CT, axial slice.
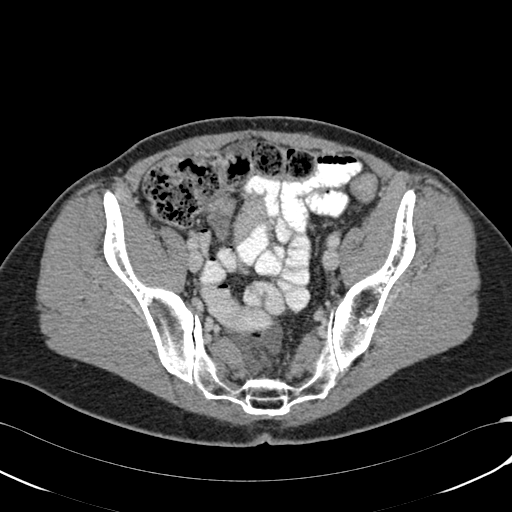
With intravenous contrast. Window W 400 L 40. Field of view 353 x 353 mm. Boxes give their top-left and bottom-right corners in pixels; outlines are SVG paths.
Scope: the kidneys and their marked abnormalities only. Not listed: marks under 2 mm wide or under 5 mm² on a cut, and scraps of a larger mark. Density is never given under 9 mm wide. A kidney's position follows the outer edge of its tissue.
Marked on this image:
The slice lies below the level of the kidneys, by roughly 10 cm; no kidney tissue is cut.